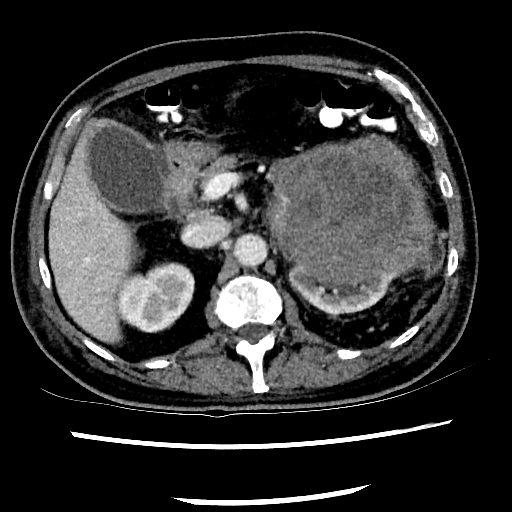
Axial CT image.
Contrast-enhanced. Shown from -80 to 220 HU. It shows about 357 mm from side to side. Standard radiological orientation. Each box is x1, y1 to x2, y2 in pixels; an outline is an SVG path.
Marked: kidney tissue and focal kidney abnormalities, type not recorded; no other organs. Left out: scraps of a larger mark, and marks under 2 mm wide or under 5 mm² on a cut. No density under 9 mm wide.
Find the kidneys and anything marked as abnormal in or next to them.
Right kidney x1=117 y1=263 x2=197 y2=334; the slice crosses its upper third. Left kidney tissue: outline M298 265L304 272L313 279L325 283L343 286H357L364 284L372 285L378 283L392 274L397 275L391 281L385 296L375 305L369 307V309H363V311L360 312L341 314L340 316H329V314L299 297L294 291L291 284L290 274L291 271Z.
| Finding | Site and notes | Size | Density | Location |
|---|---|---|---|---|
| focal abnormality, left kidney | - | 128 by 109 mm | mean about 50 HU, similar to the adjacent parenchyma (55 HU) | outline M367 137H378L388 141L398 148L406 157L410 168L419 185L429 212L433 231L431 255L421 266L406 272L393 274L379 283L373 285L365 284L358 286H342L320 282L309 277L295 263L293 256L279 241L268 221L267 205L275 188V186L269 177V169L275 162L279 160L299 156L309 150L316 149L324 145H344Z |
The right kidney shows no marked focal abnormality here.